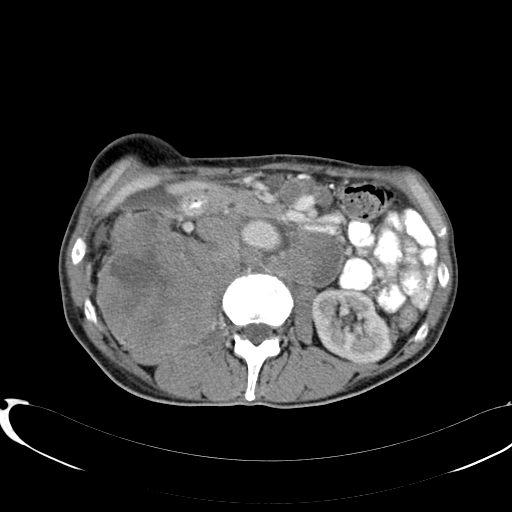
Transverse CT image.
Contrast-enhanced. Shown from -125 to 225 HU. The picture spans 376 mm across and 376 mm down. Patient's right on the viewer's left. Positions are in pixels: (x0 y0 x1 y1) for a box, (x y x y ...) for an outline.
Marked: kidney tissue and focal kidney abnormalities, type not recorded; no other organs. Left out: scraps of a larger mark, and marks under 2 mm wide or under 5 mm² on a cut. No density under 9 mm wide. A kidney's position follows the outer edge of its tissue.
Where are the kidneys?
Right kidney (93 229 106 248). Left kidney (311 288 394 364).
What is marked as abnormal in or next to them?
No focal abnormality is marked in either kidney on this image.